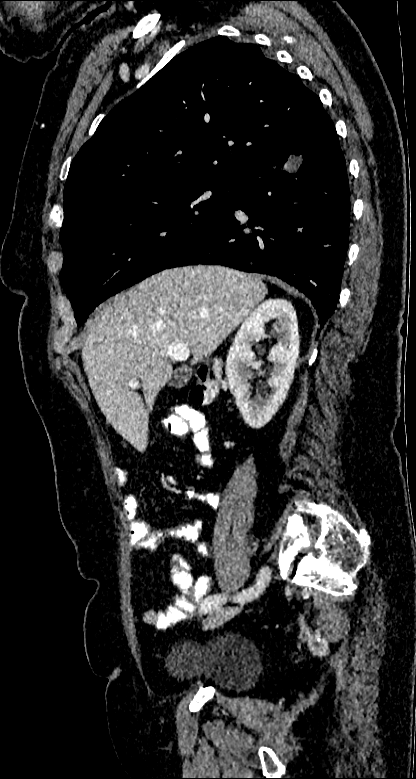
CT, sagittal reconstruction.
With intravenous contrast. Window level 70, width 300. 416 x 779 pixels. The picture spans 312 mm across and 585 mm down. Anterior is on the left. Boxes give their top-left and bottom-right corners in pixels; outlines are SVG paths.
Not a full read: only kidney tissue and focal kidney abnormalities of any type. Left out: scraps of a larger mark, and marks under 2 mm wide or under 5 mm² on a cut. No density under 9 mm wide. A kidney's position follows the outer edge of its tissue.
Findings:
Right kidney x1=223 y1=297 x2=302 y2=430.
No lesion is recorded in the right kidney on this cut.